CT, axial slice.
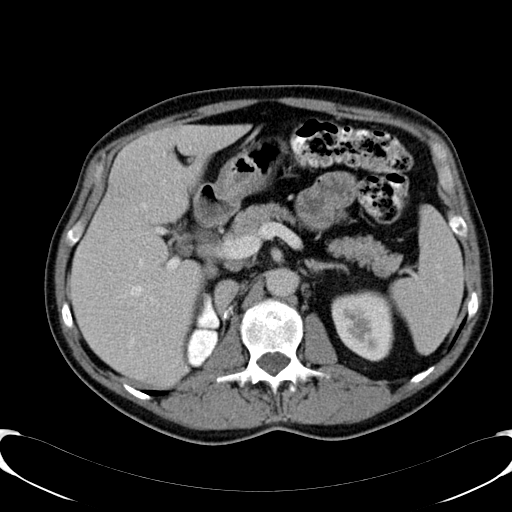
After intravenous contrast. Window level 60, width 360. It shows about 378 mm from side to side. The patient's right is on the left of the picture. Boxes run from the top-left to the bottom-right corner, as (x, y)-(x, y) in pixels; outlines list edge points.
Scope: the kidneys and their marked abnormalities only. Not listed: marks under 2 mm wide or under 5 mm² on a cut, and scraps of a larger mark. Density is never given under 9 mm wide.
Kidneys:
The right kidney is not seen on this cut. The left renal parenchyma is at (330, 291)-(393, 362); the slice crosses its upper third.